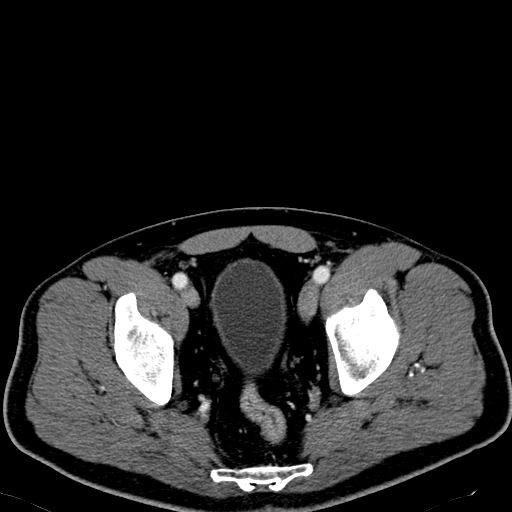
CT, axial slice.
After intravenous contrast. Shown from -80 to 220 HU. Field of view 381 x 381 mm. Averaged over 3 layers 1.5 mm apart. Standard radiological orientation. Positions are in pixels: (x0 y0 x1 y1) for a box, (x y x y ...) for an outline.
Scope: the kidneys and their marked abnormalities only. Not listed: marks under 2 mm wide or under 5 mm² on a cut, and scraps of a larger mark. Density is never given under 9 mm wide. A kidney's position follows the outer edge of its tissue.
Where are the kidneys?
The slice lies below the level of the kidneys, by roughly 16 cm; no kidney tissue is cut.
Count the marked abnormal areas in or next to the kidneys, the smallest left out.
None.